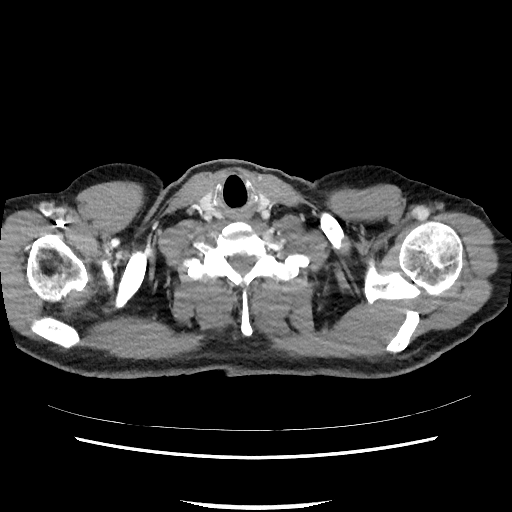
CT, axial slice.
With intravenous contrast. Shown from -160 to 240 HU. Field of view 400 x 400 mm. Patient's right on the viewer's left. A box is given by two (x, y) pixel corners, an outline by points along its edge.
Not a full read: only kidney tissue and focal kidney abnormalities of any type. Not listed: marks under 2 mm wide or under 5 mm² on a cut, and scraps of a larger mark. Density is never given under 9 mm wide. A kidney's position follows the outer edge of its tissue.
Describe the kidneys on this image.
This slice is roughly 28 cm above the level of the kidneys and shows no kidney.